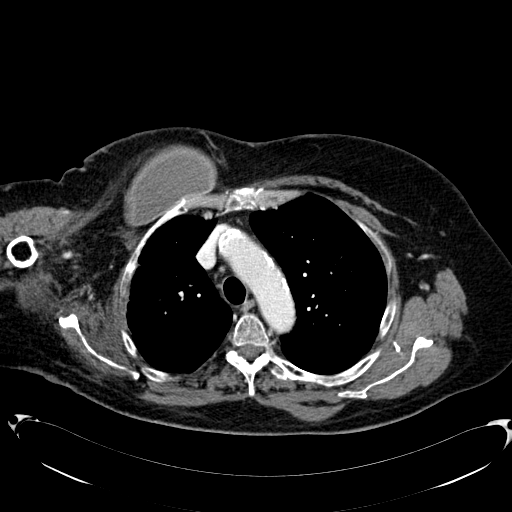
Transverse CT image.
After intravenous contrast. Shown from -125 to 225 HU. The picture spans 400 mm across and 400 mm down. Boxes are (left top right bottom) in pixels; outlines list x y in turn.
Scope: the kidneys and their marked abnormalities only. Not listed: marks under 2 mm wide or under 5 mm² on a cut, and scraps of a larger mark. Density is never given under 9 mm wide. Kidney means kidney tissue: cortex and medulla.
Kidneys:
The slice lies above the level of the kidneys, by roughly 19 cm; no kidney tissue is cut.